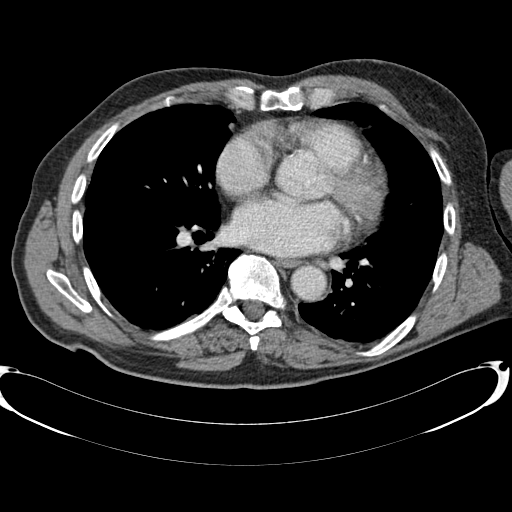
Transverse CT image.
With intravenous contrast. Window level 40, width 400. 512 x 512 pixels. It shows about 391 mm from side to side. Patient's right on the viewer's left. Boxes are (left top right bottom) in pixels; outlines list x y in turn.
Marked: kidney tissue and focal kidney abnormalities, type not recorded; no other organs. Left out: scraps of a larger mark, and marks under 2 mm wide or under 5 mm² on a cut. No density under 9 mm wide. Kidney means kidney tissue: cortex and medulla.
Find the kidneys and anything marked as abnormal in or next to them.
The slice lies above the level of the kidneys, by roughly 12 cm; no kidney tissue is cut.